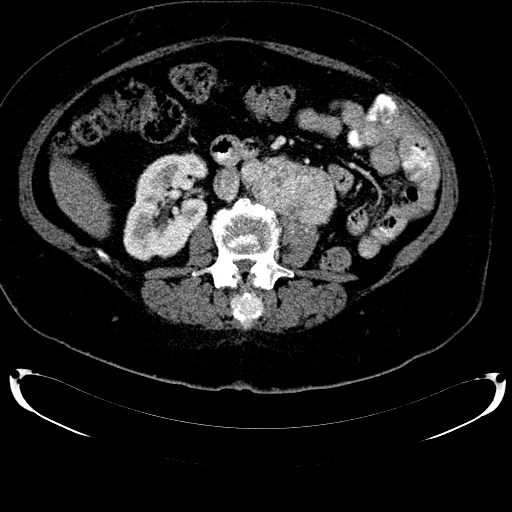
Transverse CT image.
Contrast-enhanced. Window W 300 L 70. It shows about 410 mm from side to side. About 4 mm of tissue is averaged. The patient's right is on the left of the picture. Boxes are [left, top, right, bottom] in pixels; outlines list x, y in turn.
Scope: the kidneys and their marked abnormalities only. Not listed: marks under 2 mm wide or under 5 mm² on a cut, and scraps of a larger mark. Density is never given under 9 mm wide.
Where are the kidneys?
The right renal parenchyma is at [123, 153, 208, 260]. The left kidney is absent.
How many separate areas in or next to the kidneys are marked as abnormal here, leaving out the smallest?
None to list on this cut.